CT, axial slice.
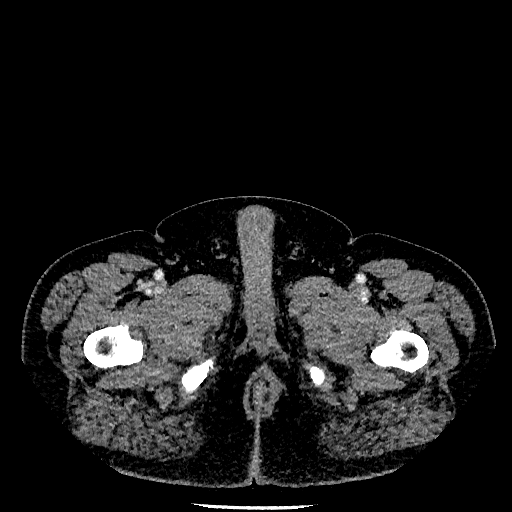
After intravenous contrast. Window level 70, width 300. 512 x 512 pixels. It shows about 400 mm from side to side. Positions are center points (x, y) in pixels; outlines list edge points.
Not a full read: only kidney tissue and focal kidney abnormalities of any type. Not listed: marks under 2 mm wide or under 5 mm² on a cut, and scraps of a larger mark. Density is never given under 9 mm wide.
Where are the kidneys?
No kidney is on this slice, which lies about 22 cm below the level of the kidney.
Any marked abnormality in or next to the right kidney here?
No.
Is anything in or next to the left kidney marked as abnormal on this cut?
No.